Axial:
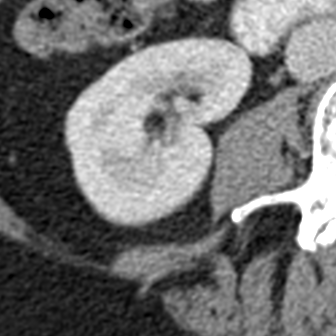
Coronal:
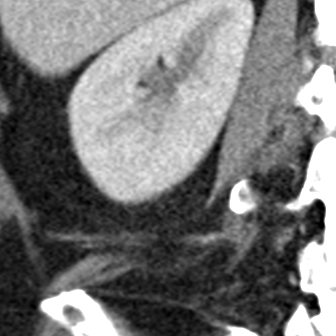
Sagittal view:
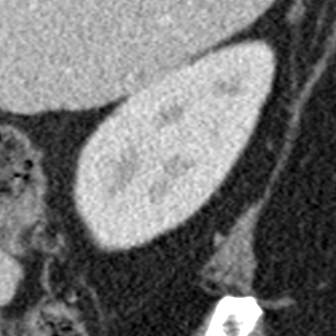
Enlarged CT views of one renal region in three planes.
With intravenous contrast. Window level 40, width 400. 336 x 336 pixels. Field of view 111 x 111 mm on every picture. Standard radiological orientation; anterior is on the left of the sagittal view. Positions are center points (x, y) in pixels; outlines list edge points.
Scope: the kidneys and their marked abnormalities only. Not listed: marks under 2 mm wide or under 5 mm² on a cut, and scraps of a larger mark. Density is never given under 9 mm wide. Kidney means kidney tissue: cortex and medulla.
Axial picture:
Right kidney tissue: outline (192, 39) (224, 40) (229, 43) (232, 48) (248, 55) (251, 63) (251, 76) (245, 93) (241, 100) (237, 102) (221, 120) (213, 121) (204, 126) (208, 137) (208, 169) (202, 182) (191, 198) (183, 201) (178, 208) (170, 214) (165, 214) (151, 220) (129, 222) (126, 220) (112, 219) (97, 211) (83, 190) (76, 165) (73, 163) (72, 154) (67, 144) (66, 123) (69, 111) (72, 105) (75, 105) (96, 81) (104, 78) (118, 62) (122, 62) (133, 54) (141, 51) (156, 48) (159, 43) (168, 43) (172, 40).
The right kidney shows no marked focal lesion here.
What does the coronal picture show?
Right kidney tissue: outline (193, 0) (250, 1) (255, 20) (245, 53) (239, 83) (218, 134) (213, 139) (198, 164) (191, 171) (170, 189) (152, 198) (140, 201) (118, 201) (109, 196) (100, 187) (84, 166) (70, 126) (69, 108) (72, 93) (76, 90) (85, 72) (95, 60) (102, 56) (114, 44) (121, 41) (139, 26) (169, 14) (183, 4).
No focal lesion is recorded in the right kidney on this cut.
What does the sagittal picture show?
Right kidney tissue: outline (239, 44) (264, 44) (269, 49) (271, 53) (270, 81) (259, 113) (246, 137) (239, 155) (229, 166) (211, 196) (206, 199) (190, 217) (149, 239) (124, 247) (111, 247) (102, 243) (87, 226) (78, 206) (77, 178) (80, 160) (88, 140) (97, 132) (107, 117) (115, 111) (131, 93) (141, 89) (155, 79) (189, 65) (204, 56).
No focal lesion is recorded in the right kidney on this cut.